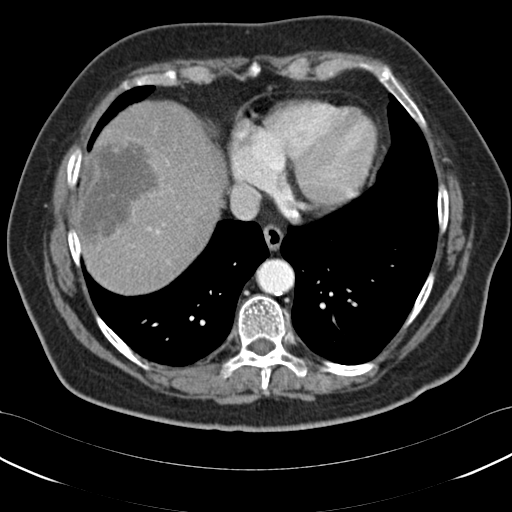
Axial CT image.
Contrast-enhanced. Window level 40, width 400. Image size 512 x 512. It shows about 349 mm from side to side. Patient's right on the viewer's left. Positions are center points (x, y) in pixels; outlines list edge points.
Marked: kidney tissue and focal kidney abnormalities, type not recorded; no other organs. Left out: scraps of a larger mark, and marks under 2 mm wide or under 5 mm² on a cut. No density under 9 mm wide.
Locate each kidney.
The slice lies above the level of the kidneys, by about 5 cm; no kidney tissue is cut.
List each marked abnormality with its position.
None.